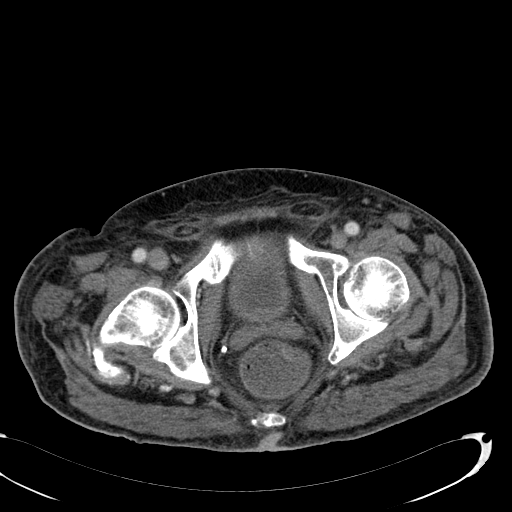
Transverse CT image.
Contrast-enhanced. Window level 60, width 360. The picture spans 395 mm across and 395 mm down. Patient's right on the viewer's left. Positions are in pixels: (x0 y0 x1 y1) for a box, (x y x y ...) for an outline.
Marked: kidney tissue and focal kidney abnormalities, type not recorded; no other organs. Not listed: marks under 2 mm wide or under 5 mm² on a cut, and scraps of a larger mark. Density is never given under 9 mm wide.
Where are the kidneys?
The slice lies below the level of the kidneys, by roughly 13 cm; no kidney tissue is cut.
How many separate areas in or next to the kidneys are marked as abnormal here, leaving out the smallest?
None.